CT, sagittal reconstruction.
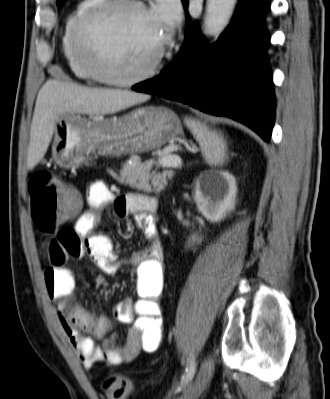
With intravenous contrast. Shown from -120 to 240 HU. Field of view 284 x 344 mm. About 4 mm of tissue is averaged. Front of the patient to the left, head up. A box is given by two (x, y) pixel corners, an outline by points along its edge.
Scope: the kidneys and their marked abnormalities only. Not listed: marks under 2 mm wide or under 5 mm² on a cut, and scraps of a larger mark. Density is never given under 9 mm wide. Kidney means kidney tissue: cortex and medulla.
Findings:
Left kidney tissue: outline (223, 172) (230, 172) (234, 174) (236, 177) (239, 189) (236, 204) (237, 208) (230, 216) (224, 218) (219, 223) (210, 223) (205, 219) (194, 205) (194, 191) (192, 183) (198, 178) (200, 190) (206, 197) (210, 197) (210, 202) (221, 200) (229, 191) (228, 185) (222, 175).
Left renal abnormality, at (187, 242)-(199, 247); seen only at its margin on this cut.
The left kidney has an abnormality of 3.2 x 2.9 cm, upper third, at (197, 168)-(230, 203); average density 5 HU, near water density.